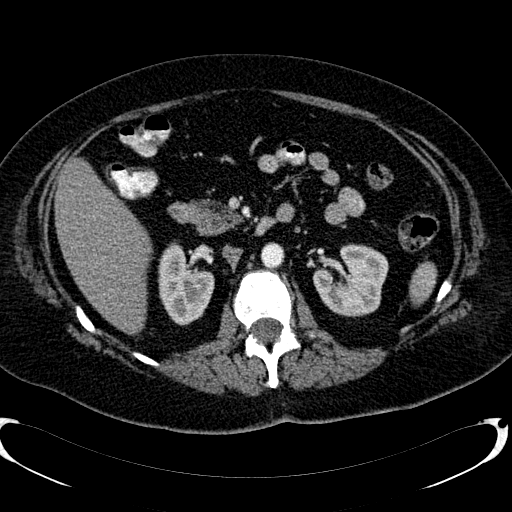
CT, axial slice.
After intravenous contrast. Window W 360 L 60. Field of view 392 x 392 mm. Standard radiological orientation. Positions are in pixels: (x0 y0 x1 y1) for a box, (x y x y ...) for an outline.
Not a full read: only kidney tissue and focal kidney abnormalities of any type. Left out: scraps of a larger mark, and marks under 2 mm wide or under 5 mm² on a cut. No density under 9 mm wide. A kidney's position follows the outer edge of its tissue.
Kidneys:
Right kidney (157 241 216 327). Left kidney tissue: (311 243 391 318).
No focal lesion is recorded in either kidney on this cut.